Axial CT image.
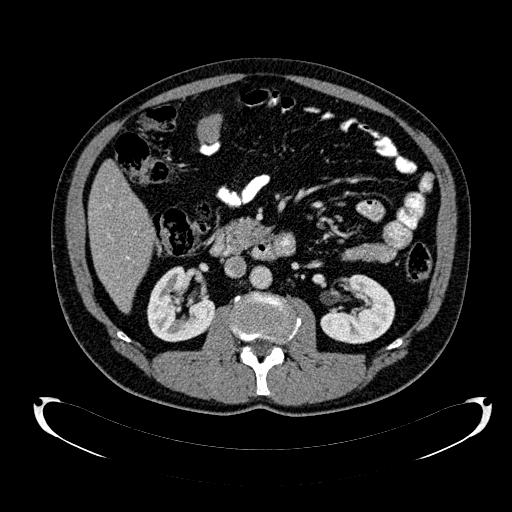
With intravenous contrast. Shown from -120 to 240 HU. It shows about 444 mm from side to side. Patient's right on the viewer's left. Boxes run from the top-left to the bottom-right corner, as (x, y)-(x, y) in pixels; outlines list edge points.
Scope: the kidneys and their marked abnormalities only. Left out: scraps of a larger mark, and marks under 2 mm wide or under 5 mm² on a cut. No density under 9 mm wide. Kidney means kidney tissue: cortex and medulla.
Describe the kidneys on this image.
Right kidney tissue: outline (176, 267) (182, 267) (184, 269) (185, 281) (177, 291) (171, 293) (169, 295) (171, 297) (169, 303) (174, 306) (176, 316) (180, 319) (184, 316) (187, 316) (190, 313) (189, 310) (191, 306) (196, 302) (202, 300) (210, 300) (214, 303) (215, 315) (211, 325) (204, 333) (194, 338) (186, 340) (166, 341) (158, 338) (149, 327) (148, 305) (153, 289) (157, 282) (168, 271); the slice crosses its mid portion. Left kidney tissue: outline (354, 275) (364, 275) (376, 281) (389, 292) (395, 305) (393, 321) (387, 331) (380, 337) (372, 341) (359, 344) (344, 343) (335, 340) (329, 337) (324, 332) (321, 326) (321, 318) (329, 313) (358, 316) (360, 313) (364, 312) (371, 307) (366, 306) (363, 300) (370, 299) (368, 299) (369, 297) (366, 294) (353, 293) (351, 290) (350, 280) (351, 277); the slice crosses its mid portion.
No abnormality is recorded in either kidney on this cut.